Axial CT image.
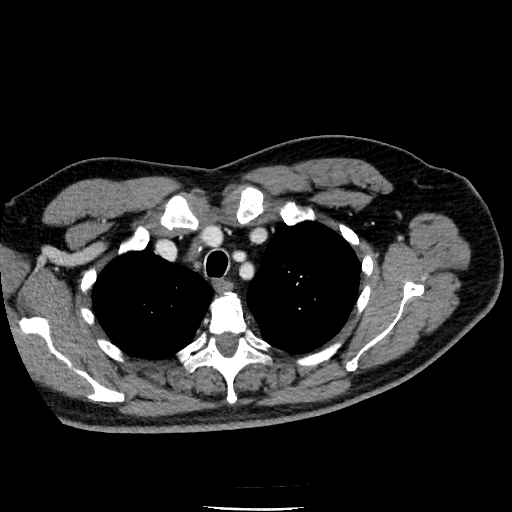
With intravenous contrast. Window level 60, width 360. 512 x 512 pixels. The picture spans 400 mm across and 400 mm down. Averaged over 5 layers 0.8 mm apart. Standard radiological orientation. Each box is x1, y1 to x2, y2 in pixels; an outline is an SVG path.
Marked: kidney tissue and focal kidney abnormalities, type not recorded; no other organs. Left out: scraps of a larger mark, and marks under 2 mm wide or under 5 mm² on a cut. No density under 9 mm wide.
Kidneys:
This slice is about 20 cm above the level of the kidney and shows no kidney.